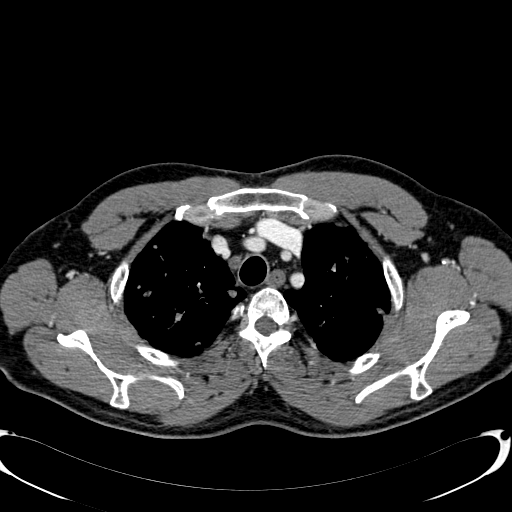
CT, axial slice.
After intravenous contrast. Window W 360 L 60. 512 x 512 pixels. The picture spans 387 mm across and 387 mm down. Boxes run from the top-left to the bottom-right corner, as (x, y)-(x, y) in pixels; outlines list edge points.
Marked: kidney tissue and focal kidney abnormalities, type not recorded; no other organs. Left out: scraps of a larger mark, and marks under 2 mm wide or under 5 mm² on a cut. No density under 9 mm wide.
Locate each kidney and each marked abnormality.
This slice is roughly 21 cm above the level of the kidney and shows no kidney.